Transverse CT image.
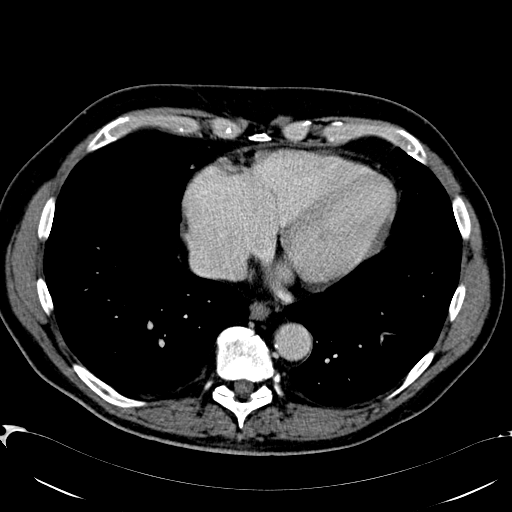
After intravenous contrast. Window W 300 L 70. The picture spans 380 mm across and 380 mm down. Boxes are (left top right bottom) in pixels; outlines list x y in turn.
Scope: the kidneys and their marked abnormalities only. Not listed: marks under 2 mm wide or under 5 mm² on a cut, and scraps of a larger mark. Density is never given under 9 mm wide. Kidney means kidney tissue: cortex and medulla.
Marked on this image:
No kidney is on this slice, which lies roughly 8 cm above the level of the kidney.